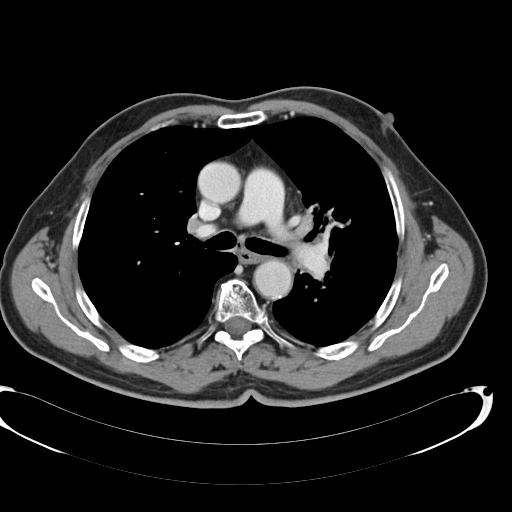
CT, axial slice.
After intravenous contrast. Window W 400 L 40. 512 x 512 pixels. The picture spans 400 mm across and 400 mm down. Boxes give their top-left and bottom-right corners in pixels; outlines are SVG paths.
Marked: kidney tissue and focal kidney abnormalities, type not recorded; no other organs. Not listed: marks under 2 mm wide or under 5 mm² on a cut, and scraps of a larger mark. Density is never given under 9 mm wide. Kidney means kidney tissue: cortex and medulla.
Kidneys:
The slice lies above the level of the kidney, by roughly 18 cm; no kidney tissue is cut.